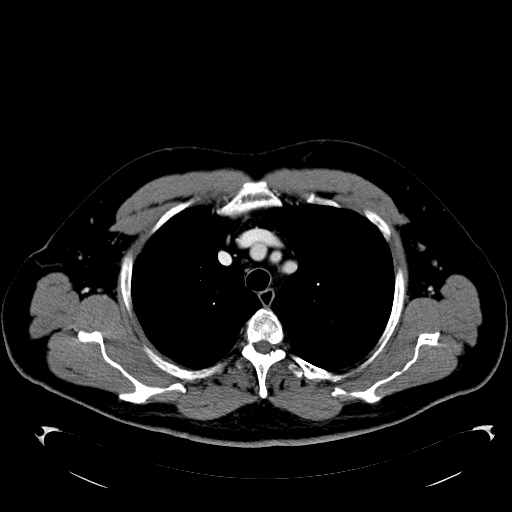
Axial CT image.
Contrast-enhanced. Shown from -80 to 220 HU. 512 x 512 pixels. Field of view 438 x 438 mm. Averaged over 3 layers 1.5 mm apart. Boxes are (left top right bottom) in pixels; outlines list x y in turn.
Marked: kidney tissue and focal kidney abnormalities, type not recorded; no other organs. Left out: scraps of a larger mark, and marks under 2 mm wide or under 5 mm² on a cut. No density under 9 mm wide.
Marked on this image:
No kidney is on this slice, which lies roughly 23 cm above the level of the kidneys.